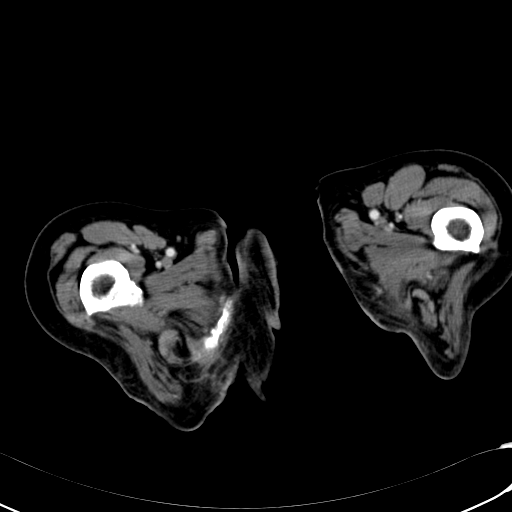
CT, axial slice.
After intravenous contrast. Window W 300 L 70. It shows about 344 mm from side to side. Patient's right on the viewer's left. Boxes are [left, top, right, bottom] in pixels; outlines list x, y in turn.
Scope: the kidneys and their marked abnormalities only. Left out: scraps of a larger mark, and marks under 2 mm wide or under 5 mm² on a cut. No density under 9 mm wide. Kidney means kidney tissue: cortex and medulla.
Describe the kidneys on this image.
The slice lies below the level of the kidneys, by roughly 24 cm; no kidney tissue is cut.